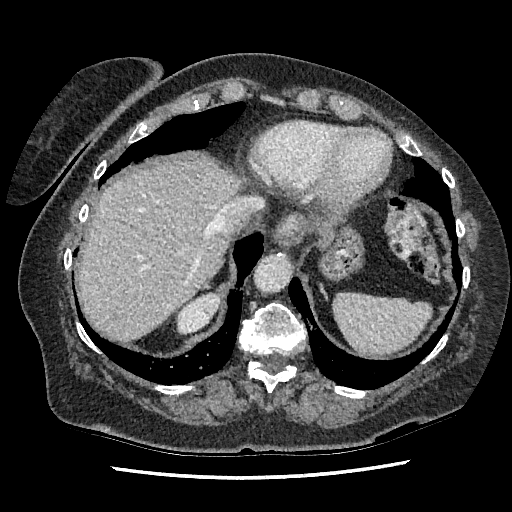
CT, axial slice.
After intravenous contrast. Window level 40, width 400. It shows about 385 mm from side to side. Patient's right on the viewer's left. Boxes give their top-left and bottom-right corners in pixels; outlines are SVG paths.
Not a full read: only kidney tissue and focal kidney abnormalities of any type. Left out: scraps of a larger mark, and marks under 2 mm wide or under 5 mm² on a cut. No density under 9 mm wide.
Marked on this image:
The right renal parenchyma is at x1=175 y1=290 x2=222 y2=337; the slice crosses its upper pole. The left kidney is not seen on this cut.
The right kidney shows no marked focal abnormality here.